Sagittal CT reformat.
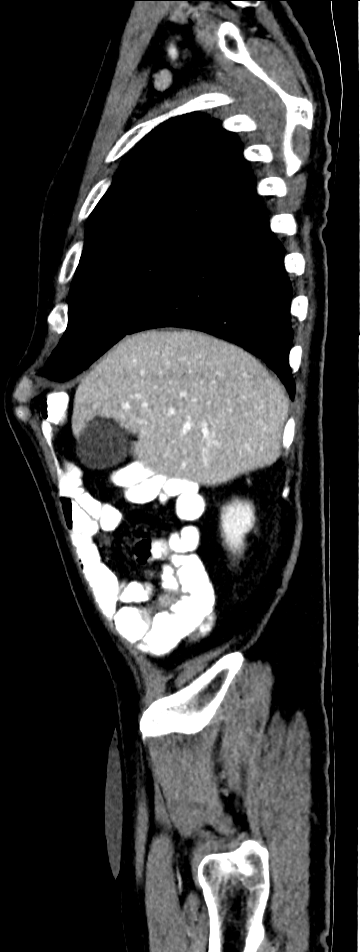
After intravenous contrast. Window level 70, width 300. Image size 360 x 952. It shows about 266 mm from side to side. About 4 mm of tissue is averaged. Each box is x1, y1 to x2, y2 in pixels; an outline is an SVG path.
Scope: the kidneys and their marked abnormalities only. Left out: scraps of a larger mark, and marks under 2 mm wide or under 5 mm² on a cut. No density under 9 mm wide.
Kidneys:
Right kidney tissue: outline M236 502L248 503L251 505L254 514V524L243 538V546L239 550H232L228 547L224 540L222 531V513L227 505Z.
No abnormality is recorded in the right kidney on this cut.